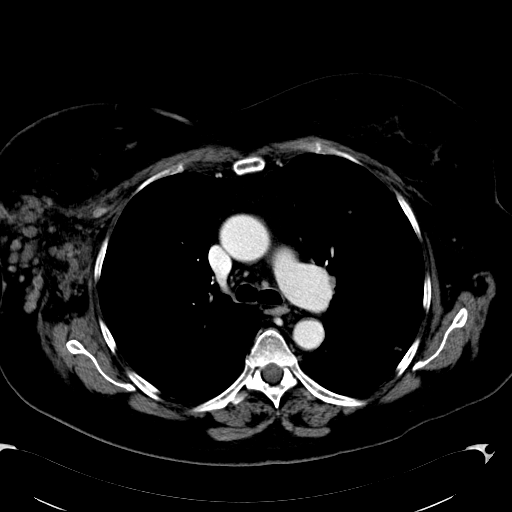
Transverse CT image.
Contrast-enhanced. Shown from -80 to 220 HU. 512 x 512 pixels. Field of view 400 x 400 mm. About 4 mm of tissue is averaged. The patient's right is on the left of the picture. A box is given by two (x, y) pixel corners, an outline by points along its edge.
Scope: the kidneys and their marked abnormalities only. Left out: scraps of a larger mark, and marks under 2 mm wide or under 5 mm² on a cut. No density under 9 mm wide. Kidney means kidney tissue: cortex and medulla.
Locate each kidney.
This slice is about 15 cm above the level of the kidneys and shows no kidney.
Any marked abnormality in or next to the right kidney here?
No.
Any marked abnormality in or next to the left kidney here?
No.